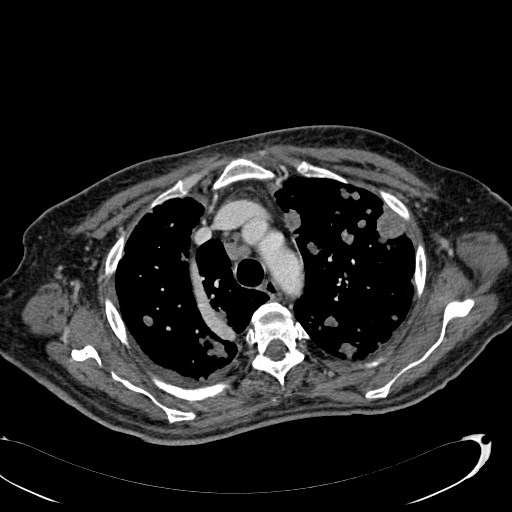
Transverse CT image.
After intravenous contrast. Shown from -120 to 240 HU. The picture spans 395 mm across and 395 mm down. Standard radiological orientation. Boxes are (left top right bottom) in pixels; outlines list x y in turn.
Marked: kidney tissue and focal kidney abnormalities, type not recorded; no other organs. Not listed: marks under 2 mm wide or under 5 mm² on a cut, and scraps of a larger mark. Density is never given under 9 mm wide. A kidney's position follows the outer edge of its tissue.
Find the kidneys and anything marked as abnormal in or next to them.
The slice lies above the level of the kidneys, by about 19 cm; no kidney tissue is cut.